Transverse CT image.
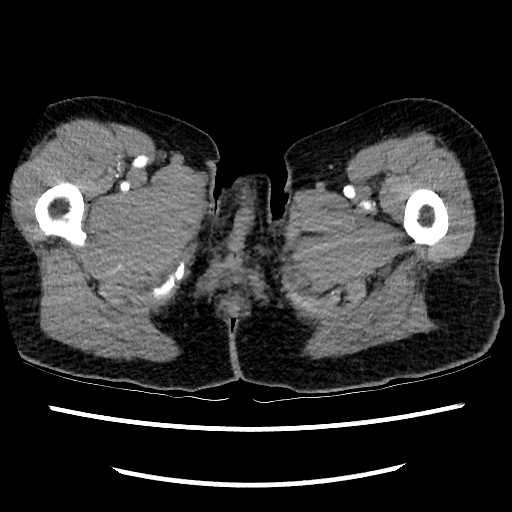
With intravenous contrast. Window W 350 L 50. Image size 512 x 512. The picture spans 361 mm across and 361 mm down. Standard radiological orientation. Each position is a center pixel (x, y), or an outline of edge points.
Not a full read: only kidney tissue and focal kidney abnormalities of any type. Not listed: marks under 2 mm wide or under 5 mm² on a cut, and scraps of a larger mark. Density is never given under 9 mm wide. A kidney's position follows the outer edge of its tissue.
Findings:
No kidney is on this slice, which lies about 21 cm below the level of the kidneys.